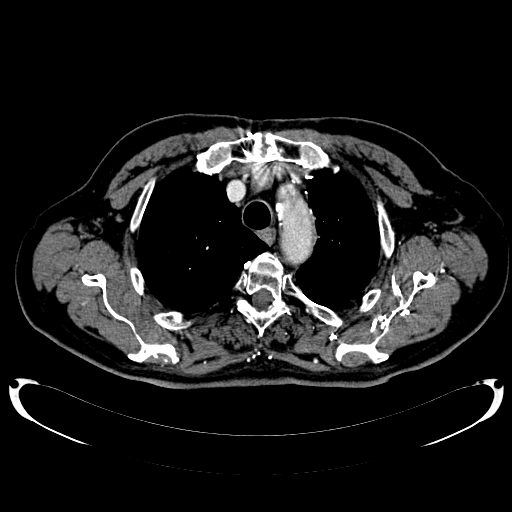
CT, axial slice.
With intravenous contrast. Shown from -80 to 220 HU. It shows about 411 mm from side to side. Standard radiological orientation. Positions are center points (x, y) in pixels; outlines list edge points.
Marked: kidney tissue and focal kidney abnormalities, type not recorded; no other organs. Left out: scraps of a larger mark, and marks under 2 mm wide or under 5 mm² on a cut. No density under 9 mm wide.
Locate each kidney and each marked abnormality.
This slice is about 22 cm above the level of the kidneys and shows no kidney.